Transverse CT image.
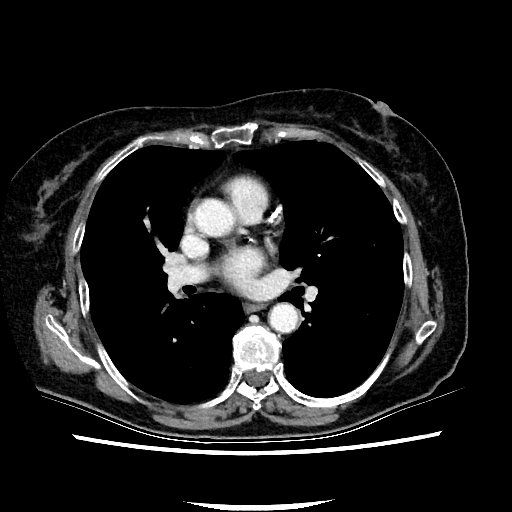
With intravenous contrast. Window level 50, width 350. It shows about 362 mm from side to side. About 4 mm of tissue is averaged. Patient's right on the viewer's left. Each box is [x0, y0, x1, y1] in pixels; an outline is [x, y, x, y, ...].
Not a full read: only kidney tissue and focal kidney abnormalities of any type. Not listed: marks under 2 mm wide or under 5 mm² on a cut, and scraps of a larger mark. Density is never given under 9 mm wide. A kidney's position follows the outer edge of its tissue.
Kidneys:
The slice lies above the level of the kidneys, by about 14 cm; no kidney tissue is cut.